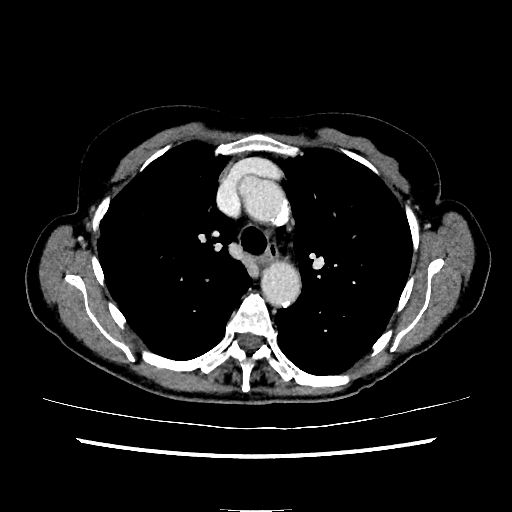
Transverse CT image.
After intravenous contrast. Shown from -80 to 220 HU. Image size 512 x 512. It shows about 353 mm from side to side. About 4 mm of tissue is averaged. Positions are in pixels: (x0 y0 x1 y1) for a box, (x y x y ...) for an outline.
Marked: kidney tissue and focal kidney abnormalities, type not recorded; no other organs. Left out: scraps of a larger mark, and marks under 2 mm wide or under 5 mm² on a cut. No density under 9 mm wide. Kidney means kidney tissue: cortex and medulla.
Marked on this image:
This slice is about 18 cm above the level of the kidneys and shows no kidney.